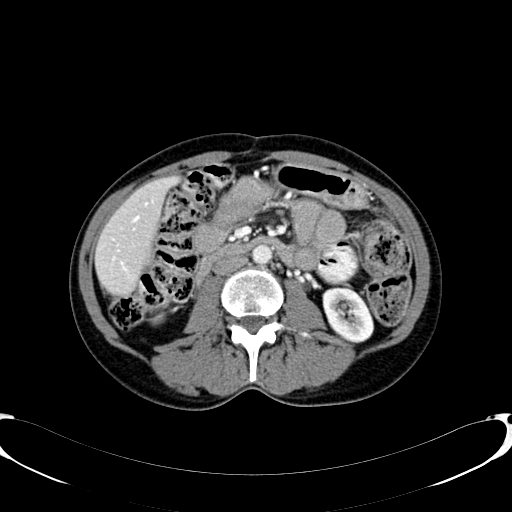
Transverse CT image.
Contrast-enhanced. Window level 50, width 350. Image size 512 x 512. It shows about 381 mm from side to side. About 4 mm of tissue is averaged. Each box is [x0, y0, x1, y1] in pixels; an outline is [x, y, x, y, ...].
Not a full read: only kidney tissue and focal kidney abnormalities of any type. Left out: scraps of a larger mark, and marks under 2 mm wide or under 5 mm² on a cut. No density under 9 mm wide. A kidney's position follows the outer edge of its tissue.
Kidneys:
Right kidney tissue: [150, 310, 167, 326]. Left kidney tissue: outline [333, 288, 344, 288, 352, 290, 367, 305, 368, 311, 370, 312, 374, 323, 374, 331, 367, 340, 361, 341, 360, 343, 353, 343, 352, 341, 344, 339, 338, 333, 333, 331, 331, 325, 329, 324, 327, 314, 325, 313, 323, 302, 324, 293, 327, 290]; the slice crosses its lower pole.
No focal abnormality is recorded in either kidney on this cut.